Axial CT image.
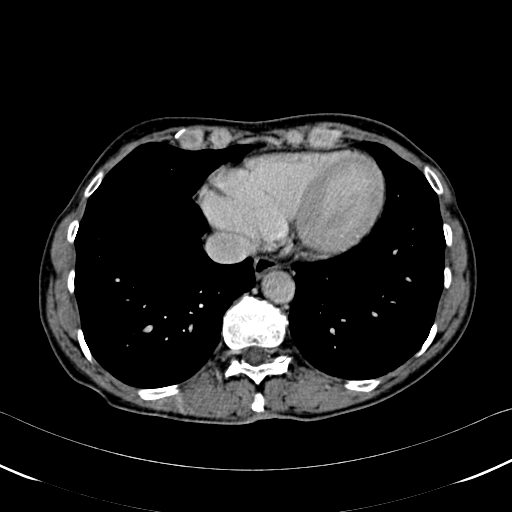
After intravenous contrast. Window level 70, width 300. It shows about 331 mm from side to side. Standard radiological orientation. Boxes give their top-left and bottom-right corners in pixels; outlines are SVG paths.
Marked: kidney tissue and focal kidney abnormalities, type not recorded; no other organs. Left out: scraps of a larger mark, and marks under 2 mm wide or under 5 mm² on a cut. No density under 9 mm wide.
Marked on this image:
This slice is about 6 cm above the level of the kidneys and shows no kidney.